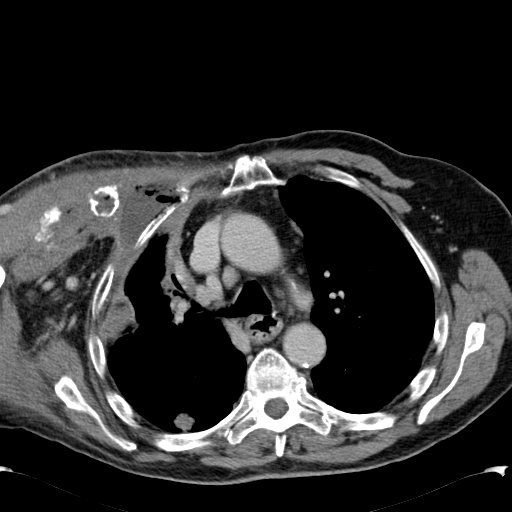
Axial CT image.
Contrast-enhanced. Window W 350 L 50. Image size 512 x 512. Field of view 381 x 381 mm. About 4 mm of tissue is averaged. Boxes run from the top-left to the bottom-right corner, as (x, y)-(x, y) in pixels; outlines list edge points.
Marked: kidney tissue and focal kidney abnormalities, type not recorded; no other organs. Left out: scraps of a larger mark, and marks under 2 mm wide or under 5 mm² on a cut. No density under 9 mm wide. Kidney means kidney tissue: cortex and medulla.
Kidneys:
This slice is roughly 18 cm above the level of the kidneys and shows no kidney.